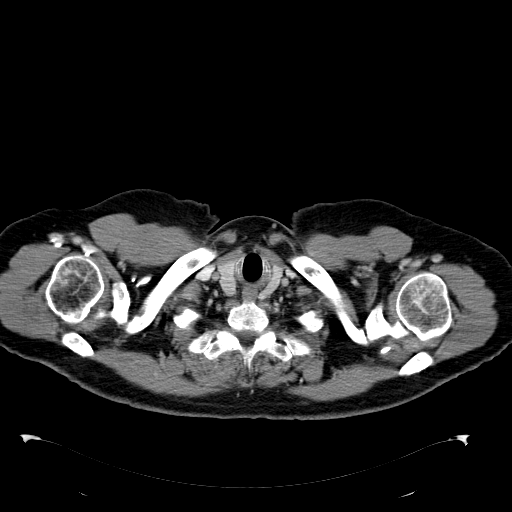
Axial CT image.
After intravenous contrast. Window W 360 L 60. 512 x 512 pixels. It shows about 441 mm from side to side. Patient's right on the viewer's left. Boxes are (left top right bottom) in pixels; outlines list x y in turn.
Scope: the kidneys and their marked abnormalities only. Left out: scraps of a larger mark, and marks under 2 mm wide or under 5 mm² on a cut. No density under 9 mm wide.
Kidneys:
This slice is roughly 24 cm above the level of the kidneys and shows no kidney.